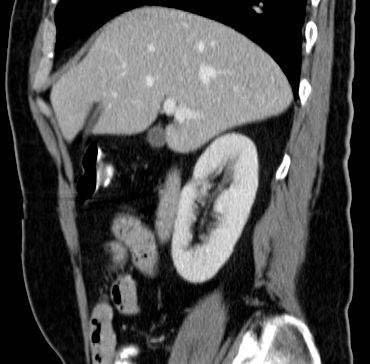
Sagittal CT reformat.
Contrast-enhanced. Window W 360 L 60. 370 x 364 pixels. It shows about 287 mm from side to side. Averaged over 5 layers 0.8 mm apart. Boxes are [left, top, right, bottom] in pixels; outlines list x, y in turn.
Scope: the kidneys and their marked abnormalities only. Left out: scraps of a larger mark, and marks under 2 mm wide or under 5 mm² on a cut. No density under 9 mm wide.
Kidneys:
Right kidney tissue: outline [230, 132, 236, 132, 248, 137, 256, 149, 258, 159, 258, 184, 256, 193, 246, 222, 234, 246, 232, 253, 212, 278, 194, 284, 189, 282, 177, 272, 177, 268, 175, 267, 174, 261, 171, 257, 171, 247, 173, 237, 175, 234, 175, 221, 178, 214, 179, 199, 182, 190, 192, 180, 195, 165, 202, 154, 215, 139].
No lesion is recorded in the right kidney on this cut.